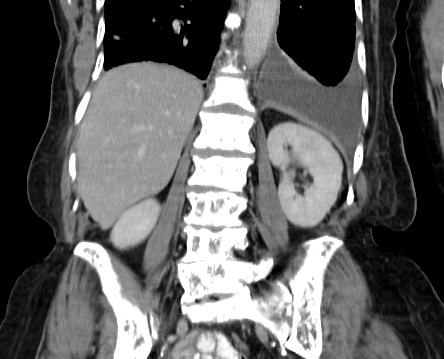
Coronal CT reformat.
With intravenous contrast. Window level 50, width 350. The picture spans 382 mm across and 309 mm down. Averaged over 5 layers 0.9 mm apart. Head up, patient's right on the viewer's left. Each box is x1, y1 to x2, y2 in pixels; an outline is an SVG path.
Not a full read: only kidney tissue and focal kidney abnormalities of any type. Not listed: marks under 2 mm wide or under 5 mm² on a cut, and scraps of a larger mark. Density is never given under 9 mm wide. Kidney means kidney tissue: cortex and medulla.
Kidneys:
Right kidney tissue: x1=108 y1=196 x2=163 y2=252. Left kidney x1=264 y1=120 x2=345 y2=230.
No focal lesion is recorded in the right kidney on this cut.